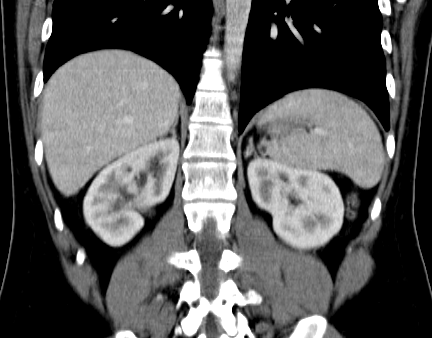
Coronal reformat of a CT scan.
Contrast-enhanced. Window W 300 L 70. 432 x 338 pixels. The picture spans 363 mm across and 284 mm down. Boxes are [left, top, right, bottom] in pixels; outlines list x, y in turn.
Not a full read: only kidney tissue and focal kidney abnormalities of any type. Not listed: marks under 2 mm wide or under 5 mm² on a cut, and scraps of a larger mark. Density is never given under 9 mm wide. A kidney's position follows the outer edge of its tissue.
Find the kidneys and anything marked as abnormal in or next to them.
Right kidney tissue: [81, 136, 182, 249]. Left kidney tissue: [245, 156, 346, 252].
No focal abnormality is marked in either kidney on this image.